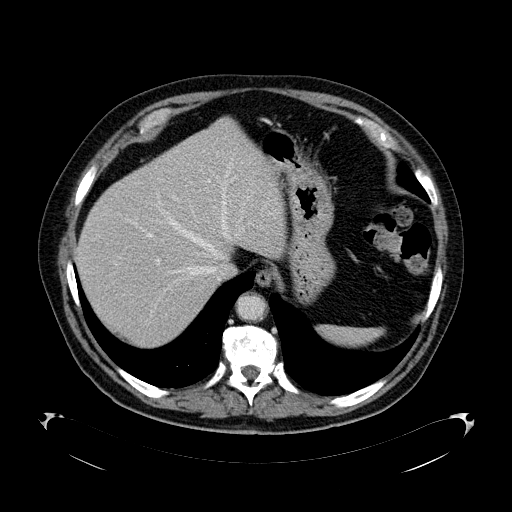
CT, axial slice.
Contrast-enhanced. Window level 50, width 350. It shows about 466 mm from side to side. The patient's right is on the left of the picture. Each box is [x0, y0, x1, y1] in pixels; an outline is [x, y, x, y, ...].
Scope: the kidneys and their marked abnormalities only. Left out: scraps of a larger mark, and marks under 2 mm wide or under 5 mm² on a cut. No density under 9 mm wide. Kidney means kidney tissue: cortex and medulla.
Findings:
The slice lies above the level of the kidneys, by about 7 cm; no kidney tissue is cut.